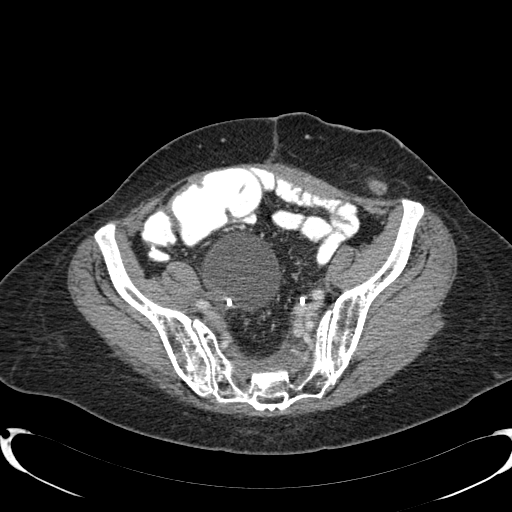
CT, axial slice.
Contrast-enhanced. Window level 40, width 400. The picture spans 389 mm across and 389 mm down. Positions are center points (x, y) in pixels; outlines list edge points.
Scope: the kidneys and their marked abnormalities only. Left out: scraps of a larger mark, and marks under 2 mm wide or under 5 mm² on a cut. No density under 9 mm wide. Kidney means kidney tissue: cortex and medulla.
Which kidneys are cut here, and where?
This slice is roughly 11 cm below the level of the kidneys and shows no kidney.
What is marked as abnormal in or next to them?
None.